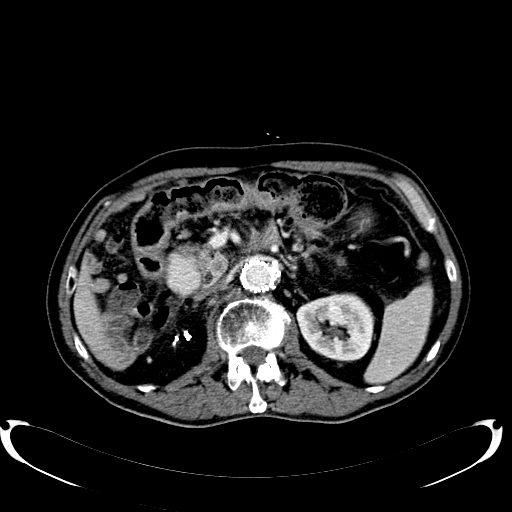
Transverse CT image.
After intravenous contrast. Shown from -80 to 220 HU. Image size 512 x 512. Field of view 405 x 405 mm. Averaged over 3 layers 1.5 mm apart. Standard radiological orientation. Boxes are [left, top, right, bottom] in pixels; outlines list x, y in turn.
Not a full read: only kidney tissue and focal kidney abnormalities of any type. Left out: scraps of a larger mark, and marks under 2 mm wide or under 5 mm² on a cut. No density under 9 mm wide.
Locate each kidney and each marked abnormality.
There is no right kidney. Left kidney tissue: [295, 293, 375, 364].
No focal abnormality is recorded in the left kidney on this cut.